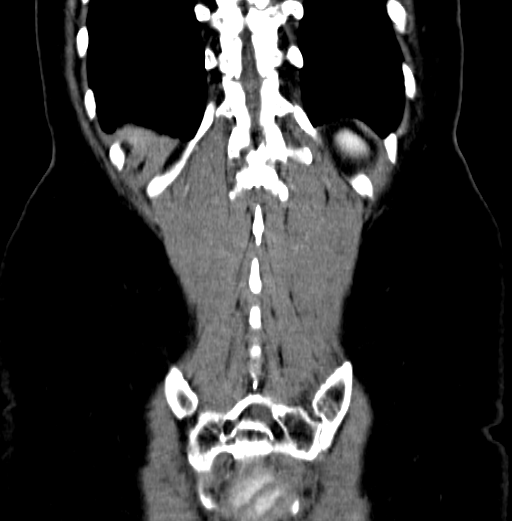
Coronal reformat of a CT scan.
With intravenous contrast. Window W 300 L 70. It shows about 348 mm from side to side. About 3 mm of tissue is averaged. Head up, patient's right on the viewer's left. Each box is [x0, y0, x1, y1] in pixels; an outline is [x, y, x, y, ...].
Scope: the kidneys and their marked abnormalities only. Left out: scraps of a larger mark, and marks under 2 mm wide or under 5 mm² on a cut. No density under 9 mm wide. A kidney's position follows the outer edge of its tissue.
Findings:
The right kidney is not seen on this cut. The left renal parenchyma is at [335, 130, 369, 155].
No focal lesion is recorded in the left kidney on this cut.